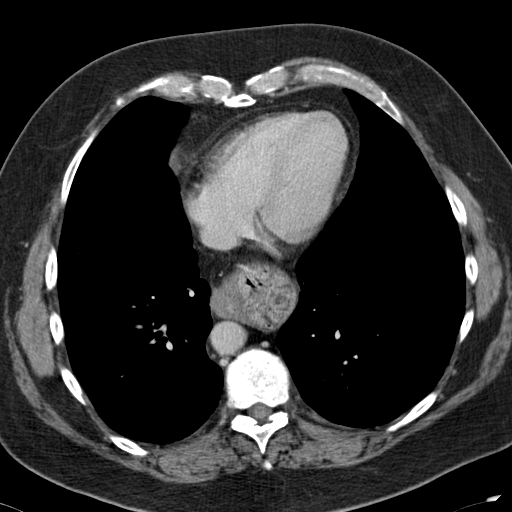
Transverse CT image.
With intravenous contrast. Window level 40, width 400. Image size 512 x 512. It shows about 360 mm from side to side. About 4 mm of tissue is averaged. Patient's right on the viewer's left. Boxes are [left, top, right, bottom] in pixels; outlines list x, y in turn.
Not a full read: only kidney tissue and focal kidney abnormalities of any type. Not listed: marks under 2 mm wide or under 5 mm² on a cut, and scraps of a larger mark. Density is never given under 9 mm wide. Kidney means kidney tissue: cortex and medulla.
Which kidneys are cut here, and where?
No kidney is on this slice, which lies roughly 8 cm above the level of the kidneys.
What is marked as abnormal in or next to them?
None.